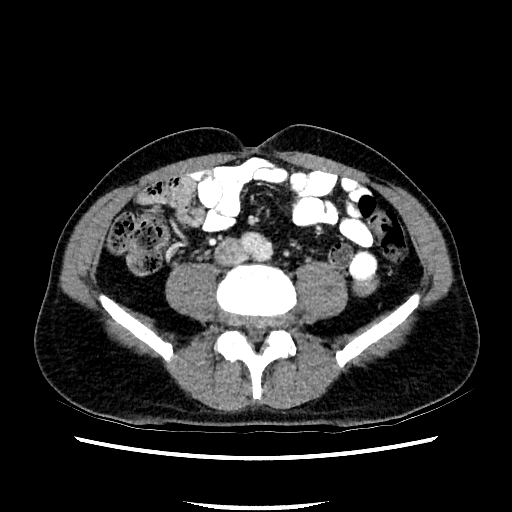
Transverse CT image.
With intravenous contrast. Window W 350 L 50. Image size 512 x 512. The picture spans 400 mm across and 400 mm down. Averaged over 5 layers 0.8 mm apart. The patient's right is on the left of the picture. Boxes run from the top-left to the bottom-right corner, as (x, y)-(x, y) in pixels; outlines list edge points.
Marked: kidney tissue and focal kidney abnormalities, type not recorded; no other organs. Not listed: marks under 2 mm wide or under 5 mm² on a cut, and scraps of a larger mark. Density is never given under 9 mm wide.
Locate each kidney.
No kidney is on this slice, which lies about 5 cm below the level of the kidneys.
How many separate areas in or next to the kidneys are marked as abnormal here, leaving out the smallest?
None.